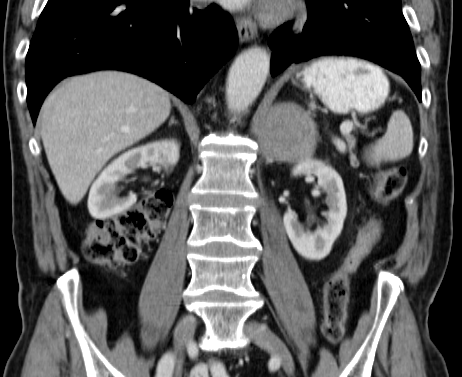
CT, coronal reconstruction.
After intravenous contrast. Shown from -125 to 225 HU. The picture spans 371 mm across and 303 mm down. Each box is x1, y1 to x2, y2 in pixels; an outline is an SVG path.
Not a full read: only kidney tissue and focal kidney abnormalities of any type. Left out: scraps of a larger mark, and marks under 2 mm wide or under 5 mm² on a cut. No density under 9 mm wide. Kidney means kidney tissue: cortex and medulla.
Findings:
Right kidney x1=85 y1=138 x2=181 y2=221. Left kidney x1=282 y1=157 x2=349 y2=262.
No lesion is recorded in either kidney on this cut.